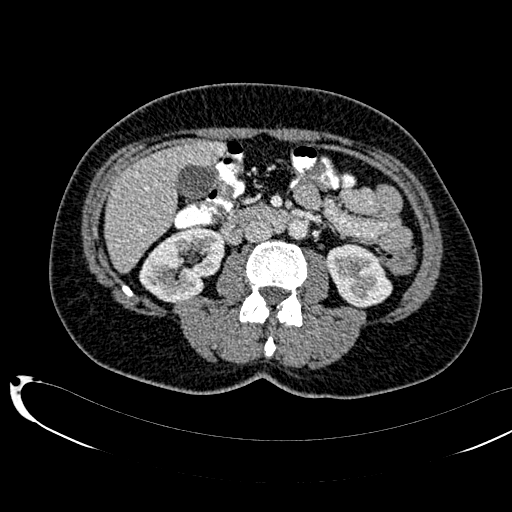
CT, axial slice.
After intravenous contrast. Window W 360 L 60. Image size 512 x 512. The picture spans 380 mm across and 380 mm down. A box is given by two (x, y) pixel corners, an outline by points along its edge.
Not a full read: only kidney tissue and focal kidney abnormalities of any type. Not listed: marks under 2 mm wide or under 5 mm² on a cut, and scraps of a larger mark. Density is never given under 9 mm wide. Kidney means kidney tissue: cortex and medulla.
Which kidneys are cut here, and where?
Right kidney tissue: (138, 227)-(226, 303). The left renal parenchyma is at (324, 243)-(392, 308), cut through its lower pole.
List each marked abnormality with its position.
No abnormality is recorded in either kidney on this cut.